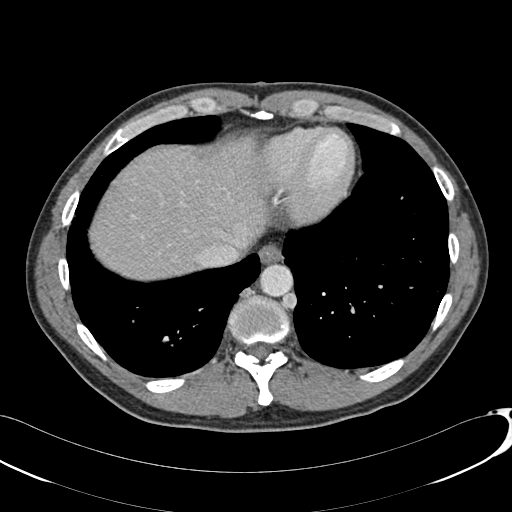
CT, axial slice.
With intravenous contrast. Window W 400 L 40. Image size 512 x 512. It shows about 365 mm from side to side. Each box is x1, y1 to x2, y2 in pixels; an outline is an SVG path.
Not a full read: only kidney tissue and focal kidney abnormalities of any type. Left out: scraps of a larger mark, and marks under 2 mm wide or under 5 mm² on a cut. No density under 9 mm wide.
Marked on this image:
The slice lies above the level of the kidneys, by about 6 cm; no kidney tissue is cut.